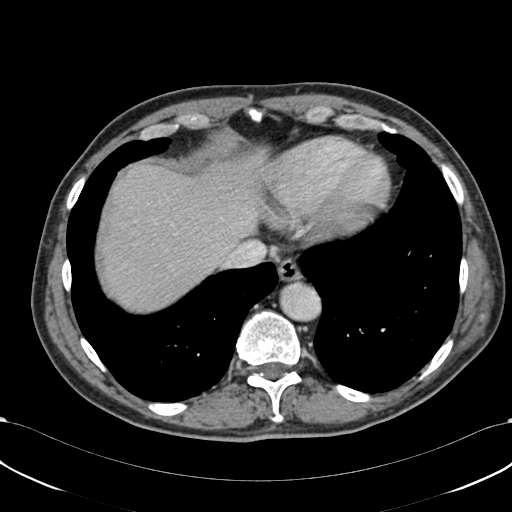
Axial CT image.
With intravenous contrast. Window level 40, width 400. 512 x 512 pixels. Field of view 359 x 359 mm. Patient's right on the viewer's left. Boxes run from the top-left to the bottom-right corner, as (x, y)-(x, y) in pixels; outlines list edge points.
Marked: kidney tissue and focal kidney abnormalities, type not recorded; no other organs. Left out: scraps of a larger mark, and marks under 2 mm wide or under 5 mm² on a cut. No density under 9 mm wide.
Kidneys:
This slice is about 7 cm above the level of the kidneys and shows no kidney.